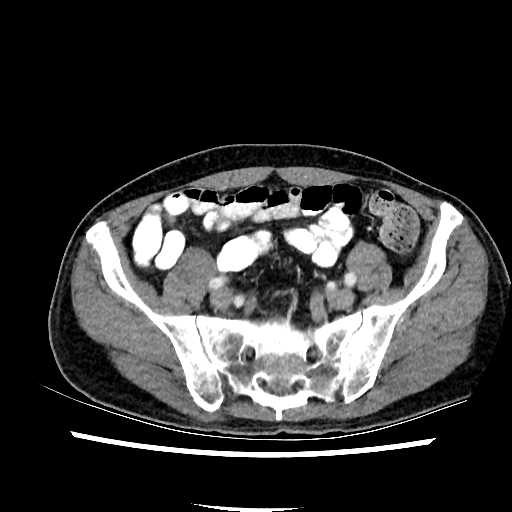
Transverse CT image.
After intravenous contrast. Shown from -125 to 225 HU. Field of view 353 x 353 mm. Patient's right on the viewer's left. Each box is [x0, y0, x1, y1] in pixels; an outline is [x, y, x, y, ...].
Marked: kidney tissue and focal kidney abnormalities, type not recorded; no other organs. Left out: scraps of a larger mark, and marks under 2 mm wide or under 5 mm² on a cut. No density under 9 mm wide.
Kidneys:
The slice lies below the level of the kidneys, by about 10 cm; no kidney tissue is cut.